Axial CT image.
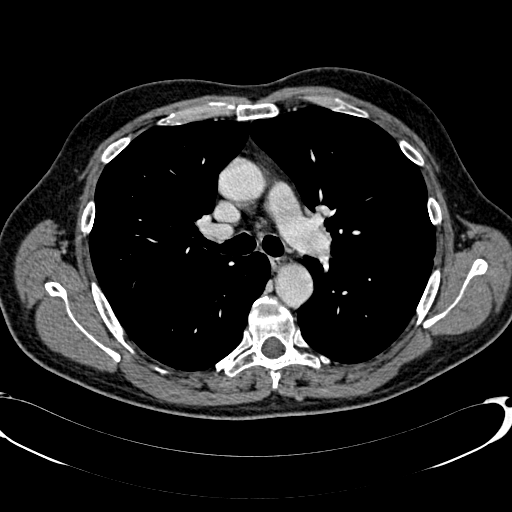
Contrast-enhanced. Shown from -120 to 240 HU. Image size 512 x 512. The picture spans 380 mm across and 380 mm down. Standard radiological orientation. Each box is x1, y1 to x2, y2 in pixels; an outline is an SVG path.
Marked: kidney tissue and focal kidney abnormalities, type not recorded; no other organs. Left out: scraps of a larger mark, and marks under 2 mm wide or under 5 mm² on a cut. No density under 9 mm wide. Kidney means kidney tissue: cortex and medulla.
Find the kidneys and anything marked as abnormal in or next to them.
No kidney is on this slice, which lies about 15 cm above the level of the kidneys.